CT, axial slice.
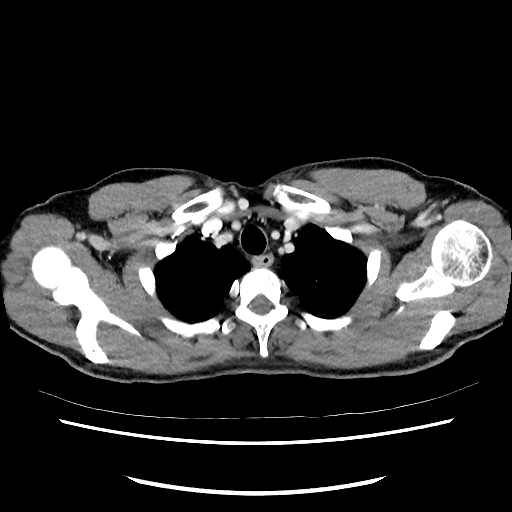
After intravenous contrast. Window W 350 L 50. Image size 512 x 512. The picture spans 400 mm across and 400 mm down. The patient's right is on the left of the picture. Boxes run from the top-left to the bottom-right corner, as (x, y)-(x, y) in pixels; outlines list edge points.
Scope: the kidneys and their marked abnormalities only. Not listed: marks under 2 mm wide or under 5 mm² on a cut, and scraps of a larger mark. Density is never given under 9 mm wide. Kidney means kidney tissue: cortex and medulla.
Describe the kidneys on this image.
This slice is about 27 cm above the level of the kidneys and shows no kidney.